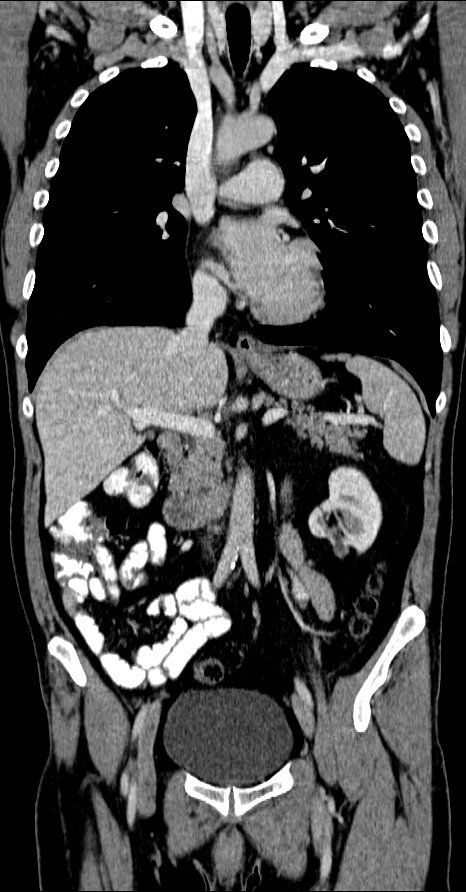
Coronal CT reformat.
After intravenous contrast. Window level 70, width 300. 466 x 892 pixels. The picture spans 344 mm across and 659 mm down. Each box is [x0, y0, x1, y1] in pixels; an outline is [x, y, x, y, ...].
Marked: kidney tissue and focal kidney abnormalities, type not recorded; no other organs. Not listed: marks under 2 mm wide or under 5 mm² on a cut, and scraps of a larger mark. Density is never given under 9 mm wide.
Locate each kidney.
The right kidney is not seen on this cut. Left kidney tissue: outline [339, 467, 353, 467, 360, 471, 369, 480, 377, 496, 377, 499, 381, 504, 381, 524, 377, 533, 376, 540, 364, 553, 359, 553, 356, 549, 347, 549, 342, 545, 342, 530, 336, 527, 339, 523, 338, 519, 334, 516, 332, 516, 328, 520, 328, 527, 335, 528, 335, 532, 333, 534, 337, 541, 337, 545, 334, 547, 329, 540, 315, 536, 309, 528, 309, 517, 317, 506, 321, 504, 326, 498, 329, 497, 330, 487, 328, 480, 330, 478, 331, 473].
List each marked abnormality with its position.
- Focal lesion of the left kidney, lower pole, 2.3 x 1.1 cm, at [332, 527, 350, 560]; attenuation near 30 HU, darker than the nearby kidney tissue (about 85 HU).